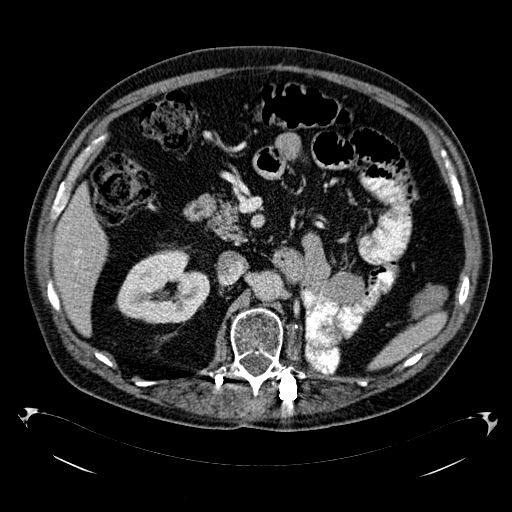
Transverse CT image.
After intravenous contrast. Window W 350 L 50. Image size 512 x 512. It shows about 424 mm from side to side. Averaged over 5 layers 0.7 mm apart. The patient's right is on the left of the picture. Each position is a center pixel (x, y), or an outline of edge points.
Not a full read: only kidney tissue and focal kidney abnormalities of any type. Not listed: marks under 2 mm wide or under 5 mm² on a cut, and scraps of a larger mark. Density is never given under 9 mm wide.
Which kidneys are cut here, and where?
Right kidney tissue: outline (162, 252) (178, 252) (187, 255) (189, 261) (183, 270) (183, 274) (184, 275) (187, 273) (198, 273) (204, 276) (209, 281) (209, 294) (207, 295) (204, 302) (197, 311) (189, 318) (181, 322) (150, 323) (140, 318) (131, 318) (128, 314) (123, 313) (121, 310) (120, 311) (119, 308) (118, 298) (123, 285) (129, 274) (139, 263) (149, 257) (160, 254). There is no left kidney.
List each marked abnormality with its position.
The right kidney shows no marked focal lesion here.